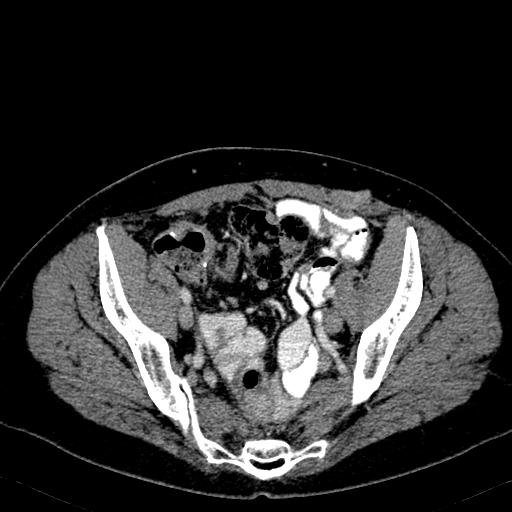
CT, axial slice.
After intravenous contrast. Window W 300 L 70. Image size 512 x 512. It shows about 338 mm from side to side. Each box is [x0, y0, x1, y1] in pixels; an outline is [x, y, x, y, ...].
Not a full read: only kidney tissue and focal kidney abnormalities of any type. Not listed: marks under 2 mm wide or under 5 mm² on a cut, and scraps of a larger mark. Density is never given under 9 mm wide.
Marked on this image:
No kidney is on this slice, which lies roughly 10 cm below the level of the kidneys.